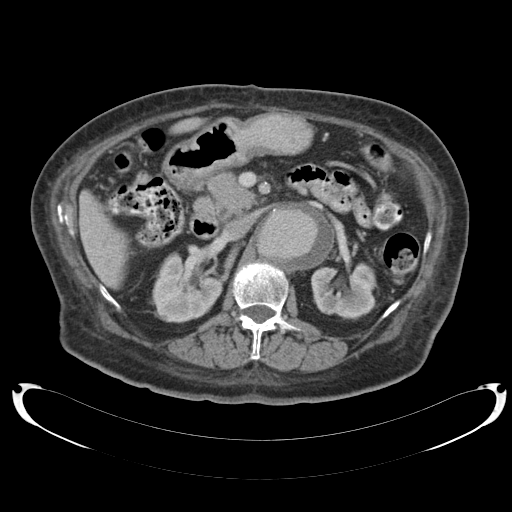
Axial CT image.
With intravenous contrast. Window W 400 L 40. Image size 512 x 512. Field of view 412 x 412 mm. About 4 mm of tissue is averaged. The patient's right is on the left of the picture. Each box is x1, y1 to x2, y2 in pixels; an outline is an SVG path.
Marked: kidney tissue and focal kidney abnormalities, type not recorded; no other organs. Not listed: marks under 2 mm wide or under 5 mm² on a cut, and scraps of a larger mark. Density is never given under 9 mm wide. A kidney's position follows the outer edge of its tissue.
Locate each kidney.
Right kidney x1=151 y1=252 x2=224 y2=324. The left renal parenchyma is at x1=310 y1=261 x2=377 y2=320.
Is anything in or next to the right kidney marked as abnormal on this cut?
Yes. Right renal abnormality, at x1=160 y1=314 x2=168 y2=322; seen only at its margin on this cut.
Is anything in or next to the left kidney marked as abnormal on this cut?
Yes. Abnormality of the left kidney, at x1=359 y1=273 x2=370 y2=280; seen only at its margin on this cut.